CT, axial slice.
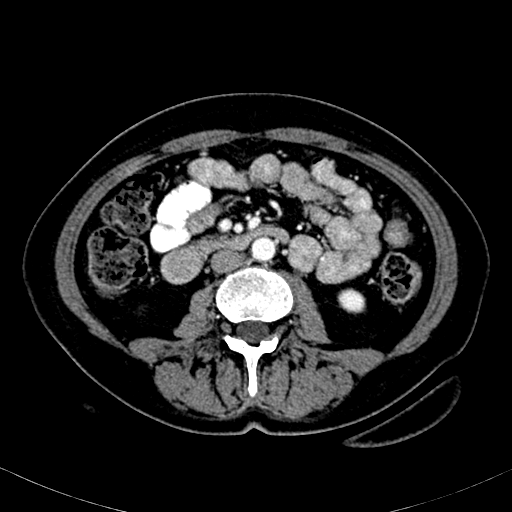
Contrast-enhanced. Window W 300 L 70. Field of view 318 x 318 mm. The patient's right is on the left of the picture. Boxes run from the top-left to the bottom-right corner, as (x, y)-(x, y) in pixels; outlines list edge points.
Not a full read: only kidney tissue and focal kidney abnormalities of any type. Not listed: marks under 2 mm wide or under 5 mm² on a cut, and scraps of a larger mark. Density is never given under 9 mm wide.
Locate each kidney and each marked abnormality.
The right kidney ends at about this level. Left kidney (337, 288)-(367, 315); the slice crosses its lower pole.
No focal abnormality is marked in the left kidney on this image.